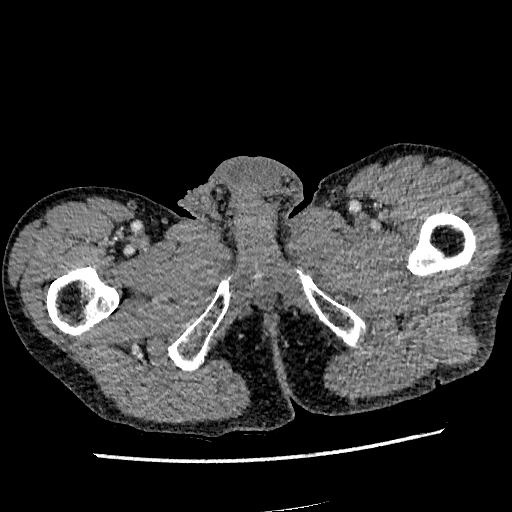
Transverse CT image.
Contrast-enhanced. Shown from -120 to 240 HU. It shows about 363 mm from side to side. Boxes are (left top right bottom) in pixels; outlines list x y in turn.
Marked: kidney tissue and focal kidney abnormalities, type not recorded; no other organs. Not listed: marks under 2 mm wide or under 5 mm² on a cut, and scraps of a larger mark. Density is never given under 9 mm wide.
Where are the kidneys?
No kidney is on this slice, which lies about 21 cm below the level of the kidneys.
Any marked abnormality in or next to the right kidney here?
No.
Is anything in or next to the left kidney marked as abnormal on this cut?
No.